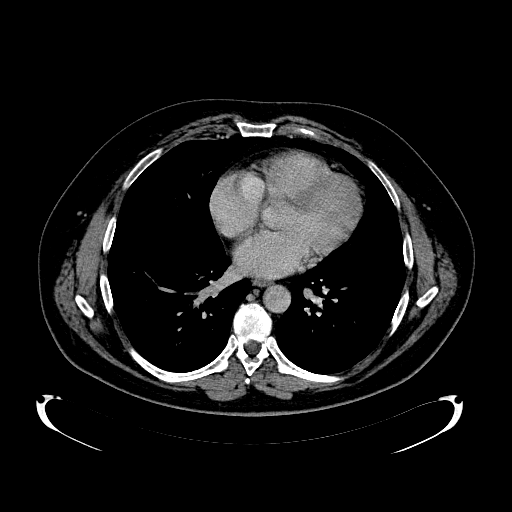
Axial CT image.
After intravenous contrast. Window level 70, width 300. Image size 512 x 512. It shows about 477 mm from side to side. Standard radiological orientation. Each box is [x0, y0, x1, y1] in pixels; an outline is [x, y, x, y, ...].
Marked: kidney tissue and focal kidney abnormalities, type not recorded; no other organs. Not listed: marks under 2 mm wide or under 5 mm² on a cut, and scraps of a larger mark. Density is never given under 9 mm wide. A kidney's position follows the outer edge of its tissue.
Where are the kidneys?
This slice is roughly 11 cm above the level of the kidneys and shows no kidney.
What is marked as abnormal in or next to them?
None.